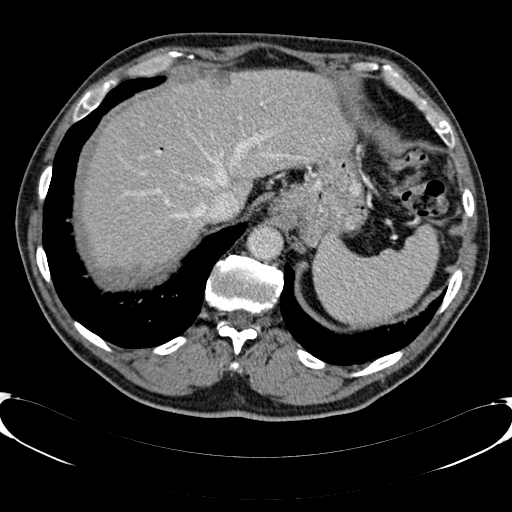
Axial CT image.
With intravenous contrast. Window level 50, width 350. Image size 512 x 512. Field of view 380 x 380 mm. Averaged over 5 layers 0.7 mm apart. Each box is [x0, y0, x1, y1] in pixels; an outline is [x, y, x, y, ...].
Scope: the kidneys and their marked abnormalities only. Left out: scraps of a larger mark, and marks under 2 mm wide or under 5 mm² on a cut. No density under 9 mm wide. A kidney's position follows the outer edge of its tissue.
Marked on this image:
No kidney is on this slice, which lies roughly 3 cm above the level of the kidneys.